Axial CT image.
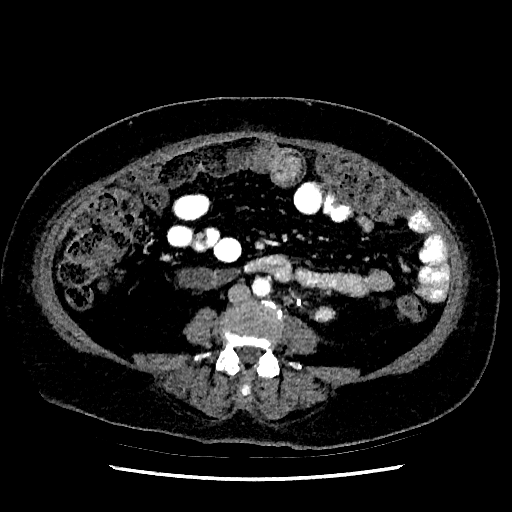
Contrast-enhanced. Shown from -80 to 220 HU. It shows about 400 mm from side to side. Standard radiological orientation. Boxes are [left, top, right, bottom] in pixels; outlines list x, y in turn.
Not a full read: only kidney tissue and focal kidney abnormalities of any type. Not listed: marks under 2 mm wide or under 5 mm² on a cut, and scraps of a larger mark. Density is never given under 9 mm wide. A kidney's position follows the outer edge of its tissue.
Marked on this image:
The right kidney ends at about this level. The left renal parenchyma is at [310, 304, 339, 325]; the slice crosses its lower third.
The left kidney shows no marked abnormality here.